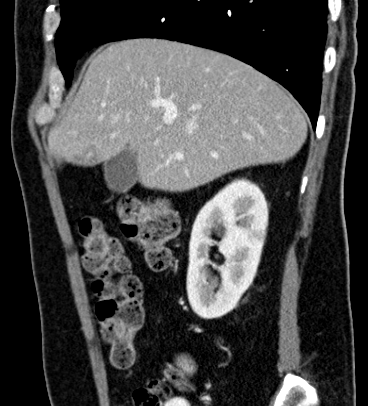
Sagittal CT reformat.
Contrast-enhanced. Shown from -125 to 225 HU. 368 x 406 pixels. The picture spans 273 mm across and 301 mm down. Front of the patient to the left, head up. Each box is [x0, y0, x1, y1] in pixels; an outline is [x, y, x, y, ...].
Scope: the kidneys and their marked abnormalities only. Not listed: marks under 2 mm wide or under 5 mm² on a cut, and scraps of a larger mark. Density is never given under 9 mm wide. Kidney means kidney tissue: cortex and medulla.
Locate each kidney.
The right renal parenchyma is at [185, 178, 269, 321].
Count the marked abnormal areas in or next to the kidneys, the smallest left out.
None.
The right kidney shows no marked focal abnormality here.